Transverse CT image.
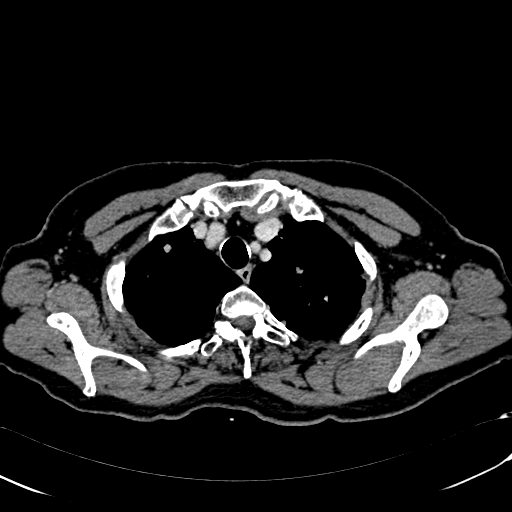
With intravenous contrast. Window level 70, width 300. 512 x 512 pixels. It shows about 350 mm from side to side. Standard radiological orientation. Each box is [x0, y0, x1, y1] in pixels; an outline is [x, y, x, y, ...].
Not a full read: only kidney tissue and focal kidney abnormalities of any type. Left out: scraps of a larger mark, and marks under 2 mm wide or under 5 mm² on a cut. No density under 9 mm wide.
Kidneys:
No kidney is on this slice, which lies roughly 24 cm above the level of the kidneys.